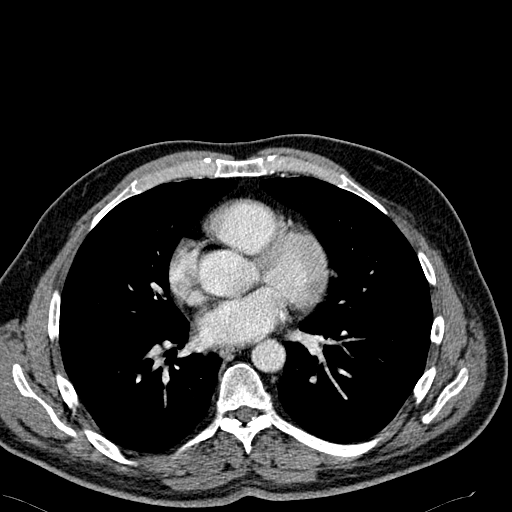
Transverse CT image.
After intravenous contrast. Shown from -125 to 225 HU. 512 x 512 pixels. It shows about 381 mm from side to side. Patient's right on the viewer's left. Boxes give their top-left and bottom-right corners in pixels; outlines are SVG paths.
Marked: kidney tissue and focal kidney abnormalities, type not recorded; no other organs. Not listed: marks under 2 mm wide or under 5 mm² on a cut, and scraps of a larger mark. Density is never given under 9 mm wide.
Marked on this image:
This slice is roughly 12 cm above the level of the kidneys and shows no kidney.